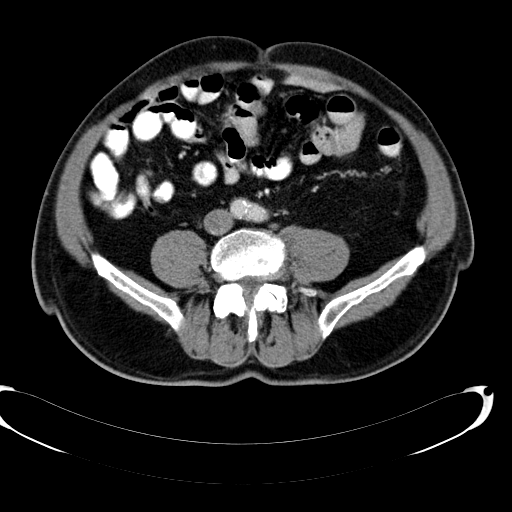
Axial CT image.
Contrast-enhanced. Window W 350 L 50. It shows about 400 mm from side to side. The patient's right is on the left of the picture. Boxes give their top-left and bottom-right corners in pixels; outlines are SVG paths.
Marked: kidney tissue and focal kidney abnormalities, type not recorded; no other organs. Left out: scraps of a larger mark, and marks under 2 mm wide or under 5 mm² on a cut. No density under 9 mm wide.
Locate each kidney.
The slice lies below the level of the kidney, by about 3 cm; no kidney tissue is cut.
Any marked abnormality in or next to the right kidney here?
No.
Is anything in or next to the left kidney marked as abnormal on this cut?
No.